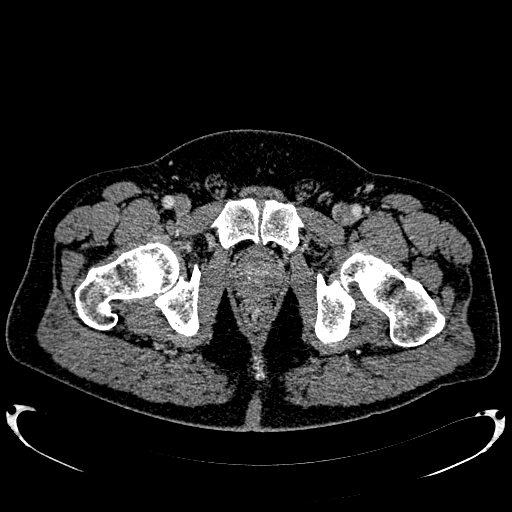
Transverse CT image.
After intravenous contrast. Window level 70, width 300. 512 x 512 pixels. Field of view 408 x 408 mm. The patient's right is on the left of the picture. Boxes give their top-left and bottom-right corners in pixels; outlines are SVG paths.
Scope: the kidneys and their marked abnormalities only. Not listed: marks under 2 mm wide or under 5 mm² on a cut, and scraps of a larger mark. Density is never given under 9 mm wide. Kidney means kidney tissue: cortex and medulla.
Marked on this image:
This slice is roughly 16 cm below the level of the kidneys and shows no kidney.